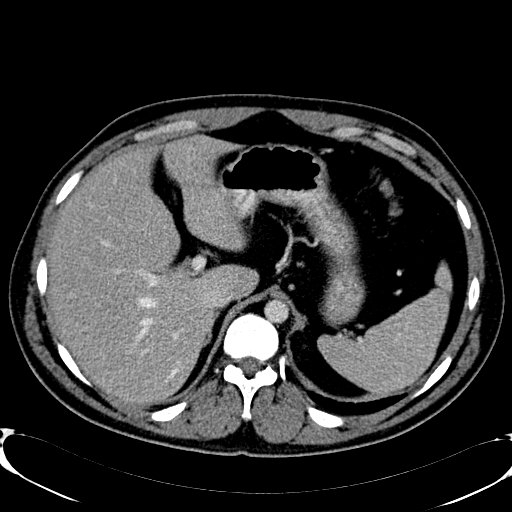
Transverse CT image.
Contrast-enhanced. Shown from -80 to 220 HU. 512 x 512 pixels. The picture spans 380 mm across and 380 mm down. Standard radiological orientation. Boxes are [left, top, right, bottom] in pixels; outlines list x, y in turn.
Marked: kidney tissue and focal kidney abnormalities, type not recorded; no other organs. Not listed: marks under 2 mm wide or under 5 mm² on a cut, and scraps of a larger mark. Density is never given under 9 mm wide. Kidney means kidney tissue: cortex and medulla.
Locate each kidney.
This slice is less than 3 cm above the level of the kidneys and shows no kidney.
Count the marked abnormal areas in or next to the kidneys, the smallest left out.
None.